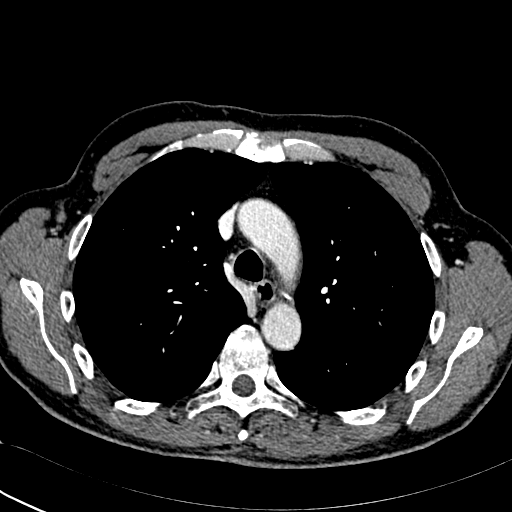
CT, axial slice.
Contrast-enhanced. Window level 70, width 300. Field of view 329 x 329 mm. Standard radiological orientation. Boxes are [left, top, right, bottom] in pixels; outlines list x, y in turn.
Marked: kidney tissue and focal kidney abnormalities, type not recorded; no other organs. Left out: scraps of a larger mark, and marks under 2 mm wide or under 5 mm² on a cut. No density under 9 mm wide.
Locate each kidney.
The slice lies above the level of the kidney, by about 19 cm; no kidney tissue is cut.
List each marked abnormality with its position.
None.